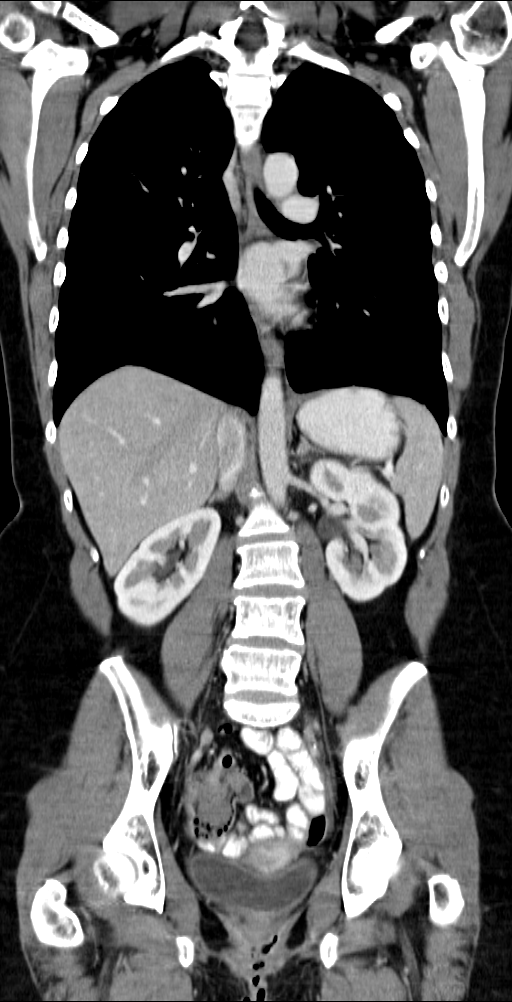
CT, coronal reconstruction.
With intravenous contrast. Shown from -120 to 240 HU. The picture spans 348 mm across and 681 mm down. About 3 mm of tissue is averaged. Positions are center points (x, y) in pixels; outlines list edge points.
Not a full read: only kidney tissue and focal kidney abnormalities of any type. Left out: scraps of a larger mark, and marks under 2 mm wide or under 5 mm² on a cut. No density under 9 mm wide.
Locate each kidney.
Right kidney tissue: outline (202, 508) (211, 508) (217, 510) (221, 519) (221, 526) (218, 538) (213, 548) (214, 551) (211, 555) (208, 566) (201, 580) (185, 599) (161, 622) (154, 625) (143, 625) (126, 617) (120, 611) (118, 606) (118, 599) (114, 591) (115, 580) (126, 561) (134, 553) (144, 539) (153, 532) (179, 516). Left kidney tissue: outline (323, 459) (337, 460) (352, 471) (359, 472) (369, 478) (379, 481) (388, 488) (398, 500) (398, 507) (400, 513) (399, 525) (403, 532) (406, 544) (407, 562) (405, 569) (399, 580) (393, 585) (387, 585) (384, 591) (379, 596) (371, 600) (363, 602) (357, 602) (353, 600) (342, 590) (328, 567) (326, 560) (326, 550) (329, 543) (333, 541) (340, 541) (344, 543) (345, 562) (349, 562) (353, 558) (358, 558) (364, 565) (365, 565) (368, 562) (365, 560) (371, 552) (376, 542) (368, 532) (364, 531) (366, 529) (362, 527) (362, 525) (352, 516) (351, 507) (346, 501) (333, 501) (330, 497) (325, 496) (315, 489) (311, 482) (311, 468) (313, 464).
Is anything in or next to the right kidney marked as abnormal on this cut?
No. The right kidney shows no marked focal abnormality here.
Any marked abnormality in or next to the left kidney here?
No. No focal abnormality is marked in the left kidney on this image.